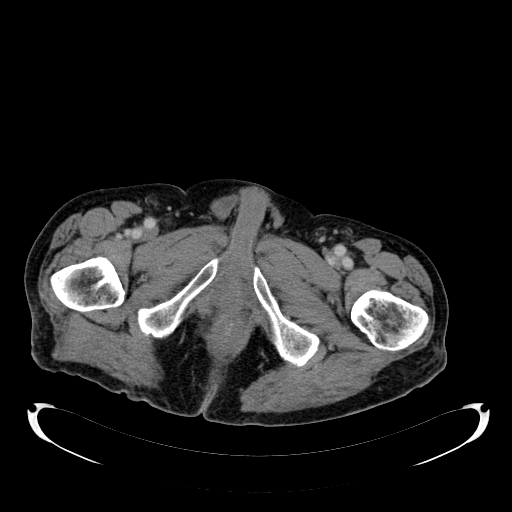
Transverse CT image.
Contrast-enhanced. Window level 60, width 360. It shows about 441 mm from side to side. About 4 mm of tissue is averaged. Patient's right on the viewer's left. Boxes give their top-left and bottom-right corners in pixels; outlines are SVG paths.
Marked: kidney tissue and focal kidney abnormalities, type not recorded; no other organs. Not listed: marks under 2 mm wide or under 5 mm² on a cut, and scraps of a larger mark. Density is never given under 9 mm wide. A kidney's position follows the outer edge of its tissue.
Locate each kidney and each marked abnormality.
The slice lies below the level of the kidneys, by roughly 18 cm; no kidney tissue is cut.